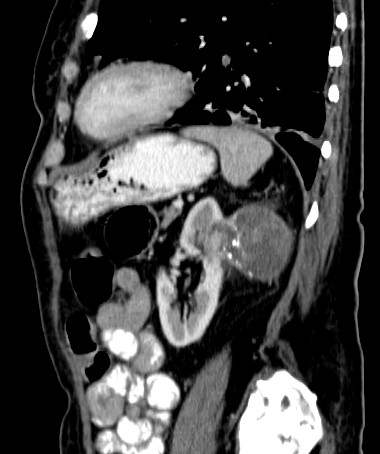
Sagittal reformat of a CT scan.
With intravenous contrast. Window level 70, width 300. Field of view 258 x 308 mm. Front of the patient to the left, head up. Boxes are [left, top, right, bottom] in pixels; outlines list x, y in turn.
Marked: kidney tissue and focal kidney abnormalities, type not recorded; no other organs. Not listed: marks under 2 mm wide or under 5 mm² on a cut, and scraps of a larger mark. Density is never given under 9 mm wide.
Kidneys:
Left kidney tissue: outline [207, 197, 212, 197, 215, 199, 219, 209, 229, 217, 228, 221, 216, 221, 208, 226, 208, 227, 210, 228, 208, 241, 214, 245, 216, 248, 215, 251, 222, 255, 222, 258, 231, 267, 224, 273, 217, 308, 205, 332, 196, 342, 186, 347, 173, 347, 165, 337, 162, 329, 161, 315, 158, 307, 156, 294, 157, 281, 161, 271, 165, 270, 173, 284, 173, 304, 177, 306, 180, 314, 182, 317, 191, 308, 191, 304, 195, 298, 196, 290, 200, 284, 200, 280, 205, 279, 205, 272, 200, 264, 198, 256, 189, 253, 180, 244, 180, 239, 183, 234, 183, 227, 186, 220, 198, 202, 201, 199].
Focal abnormality of the left kidney, posterior part, 60 x 50 mm, outline [250, 204, 269, 205, 274, 209, 275, 213, 289, 226, 292, 231, 293, 241, 290, 246, 292, 250, 288, 256, 289, 262, 282, 269, 277, 277, 270, 280, 259, 280, 256, 277, 246, 276, 242, 271, 238, 270, 235, 266, 229, 265, 224, 261, 222, 259, 224, 256, 215, 252, 217, 249, 208, 242, 208, 237, 210, 234, 210, 229, 208, 228, 209, 224, 215, 221, 227, 221, 233, 213, 240, 208]; mean about 50 HU, hypodense to the adjacent parenchyma (85 HU).